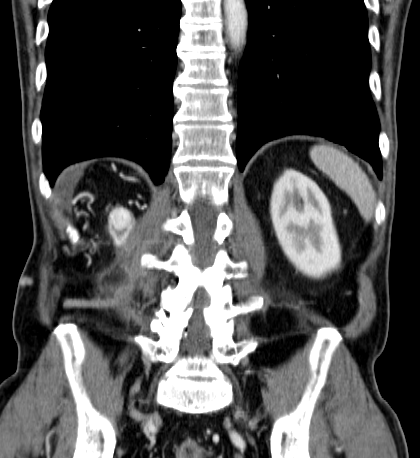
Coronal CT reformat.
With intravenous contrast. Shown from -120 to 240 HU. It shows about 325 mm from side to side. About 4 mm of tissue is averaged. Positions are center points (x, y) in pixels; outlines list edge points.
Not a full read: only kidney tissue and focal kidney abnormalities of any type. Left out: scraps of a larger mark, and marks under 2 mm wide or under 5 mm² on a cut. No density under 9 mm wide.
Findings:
No right kidney on this image. Left kidney tissue: outline (286, 169) (295, 169) (311, 178) (324, 192) (326, 198) (329, 201) (335, 230) (341, 248) (342, 261) (337, 270) (327, 274) (324, 277) (310, 277) (298, 270) (283, 252) (275, 233) (271, 216) (272, 192) (276, 181) (283, 171).
No focal abnormality is marked in the left kidney on this image.